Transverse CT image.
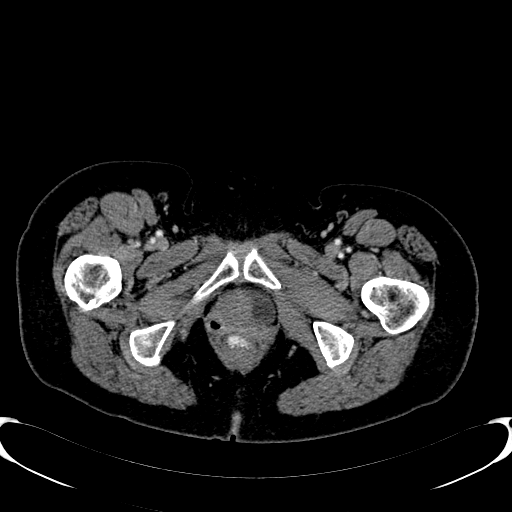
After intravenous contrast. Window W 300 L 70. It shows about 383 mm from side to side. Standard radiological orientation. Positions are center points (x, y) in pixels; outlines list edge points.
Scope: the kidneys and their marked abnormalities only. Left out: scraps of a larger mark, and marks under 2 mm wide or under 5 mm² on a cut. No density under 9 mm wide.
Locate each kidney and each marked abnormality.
The slice lies below the level of the kidneys, by about 20 cm; no kidney tissue is cut.